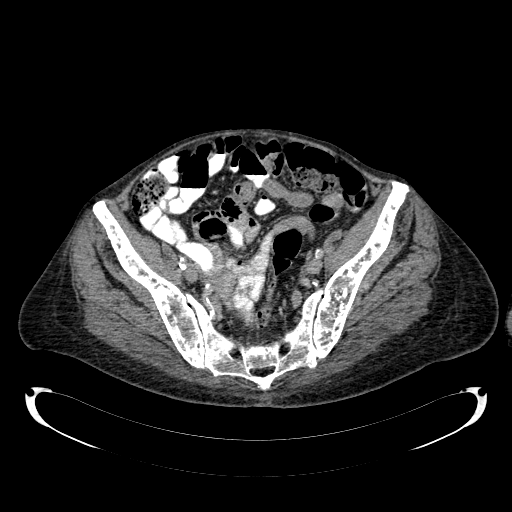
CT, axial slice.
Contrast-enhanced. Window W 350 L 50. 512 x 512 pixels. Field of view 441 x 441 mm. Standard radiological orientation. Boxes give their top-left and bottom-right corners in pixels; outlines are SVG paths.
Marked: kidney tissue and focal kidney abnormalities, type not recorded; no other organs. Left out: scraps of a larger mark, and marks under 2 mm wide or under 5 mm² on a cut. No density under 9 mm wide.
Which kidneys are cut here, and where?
No kidney is on this slice, which lies roughly 5 cm below the level of the kidneys.
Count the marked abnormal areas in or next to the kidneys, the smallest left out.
None.